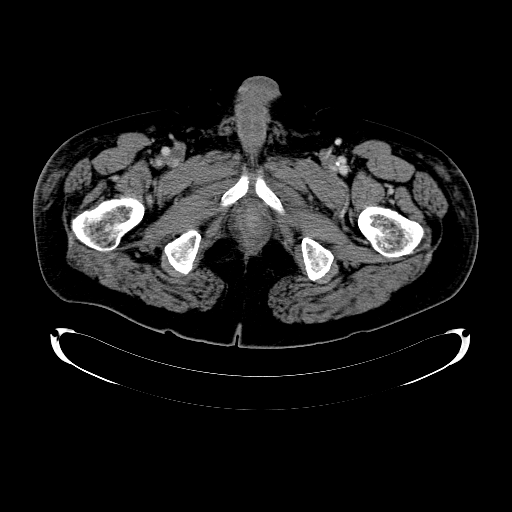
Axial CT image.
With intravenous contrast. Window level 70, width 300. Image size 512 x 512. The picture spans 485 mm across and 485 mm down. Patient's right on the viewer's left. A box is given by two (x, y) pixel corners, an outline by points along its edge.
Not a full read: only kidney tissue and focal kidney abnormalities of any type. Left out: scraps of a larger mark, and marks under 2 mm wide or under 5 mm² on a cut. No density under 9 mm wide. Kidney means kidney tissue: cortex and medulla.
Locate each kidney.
The slice lies below the level of the kidneys, by about 20 cm; no kidney tissue is cut.
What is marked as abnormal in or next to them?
None.